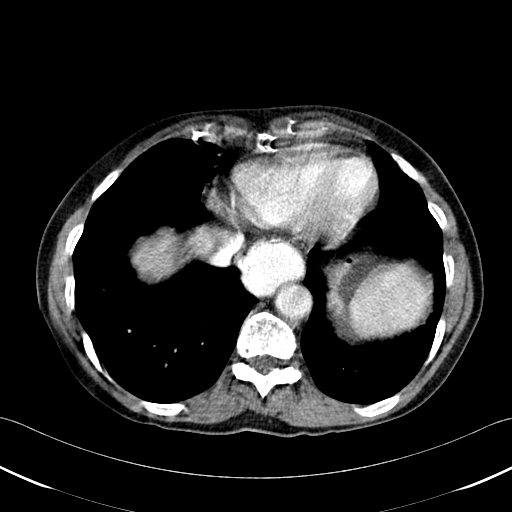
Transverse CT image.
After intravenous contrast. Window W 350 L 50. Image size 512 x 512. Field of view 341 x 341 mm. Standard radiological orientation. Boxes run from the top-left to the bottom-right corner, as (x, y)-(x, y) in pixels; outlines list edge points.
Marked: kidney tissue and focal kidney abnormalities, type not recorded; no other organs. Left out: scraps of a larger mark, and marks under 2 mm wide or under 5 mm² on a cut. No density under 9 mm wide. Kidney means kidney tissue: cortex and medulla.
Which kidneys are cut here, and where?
No kidney is on this slice, which lies roughly 3 cm above the level of the kidneys.
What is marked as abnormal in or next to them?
None.